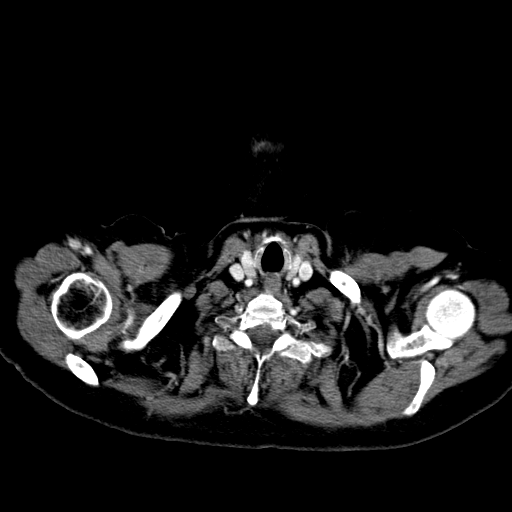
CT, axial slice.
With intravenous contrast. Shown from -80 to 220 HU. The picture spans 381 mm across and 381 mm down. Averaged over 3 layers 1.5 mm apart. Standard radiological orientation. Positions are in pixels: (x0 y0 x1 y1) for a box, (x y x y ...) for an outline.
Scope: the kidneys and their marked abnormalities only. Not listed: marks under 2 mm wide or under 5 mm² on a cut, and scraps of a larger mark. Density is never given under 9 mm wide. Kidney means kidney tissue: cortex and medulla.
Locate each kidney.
This slice is about 21 cm above the level of the kidneys and shows no kidney.
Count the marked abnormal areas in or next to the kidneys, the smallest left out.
None.